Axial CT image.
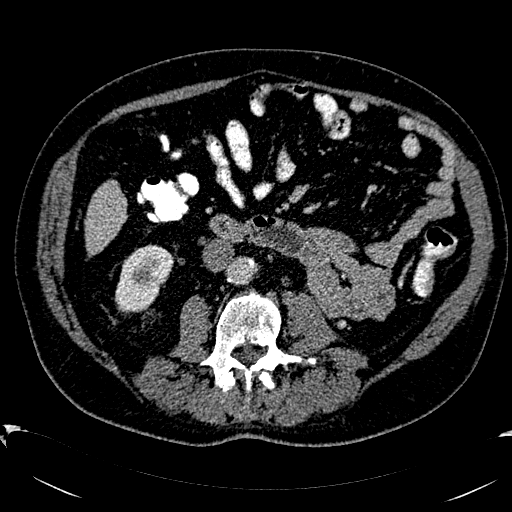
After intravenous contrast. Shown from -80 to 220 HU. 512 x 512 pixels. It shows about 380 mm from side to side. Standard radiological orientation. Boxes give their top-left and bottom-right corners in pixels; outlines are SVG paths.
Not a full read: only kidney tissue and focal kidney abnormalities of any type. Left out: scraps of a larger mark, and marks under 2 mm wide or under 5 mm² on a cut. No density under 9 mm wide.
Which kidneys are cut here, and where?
Right kidney x1=114 y1=243 x2=176 y2=313; the slice crosses its lower third. No left kidney on this image.
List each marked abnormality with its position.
No focal abnormality is marked in the right kidney on this image.